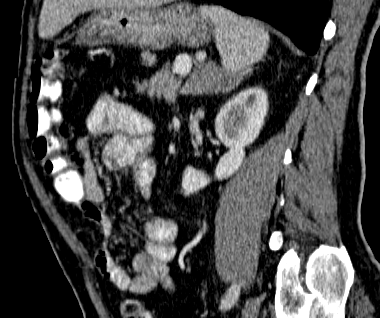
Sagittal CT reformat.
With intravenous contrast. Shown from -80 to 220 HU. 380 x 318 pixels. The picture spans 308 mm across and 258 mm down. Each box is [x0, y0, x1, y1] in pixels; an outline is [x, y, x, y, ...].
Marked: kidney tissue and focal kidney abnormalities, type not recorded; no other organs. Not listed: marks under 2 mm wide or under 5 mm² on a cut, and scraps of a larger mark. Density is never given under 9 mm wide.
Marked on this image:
Left kidney tissue: in two parts, outline [186, 167, 195, 167, 197, 170, 201, 170, 207, 174, 210, 178, 210, 181, 207, 185, 200, 189, 198, 192, 194, 192, 189, 196, 185, 196, 183, 190, 181, 188, 181, 182, 183, 180, 184, 170] and outline [248, 87, 263, 87, 265, 89, 265, 91, 268, 94, 269, 103, 267, 116, 265, 118, 264, 124, 258, 137, 256, 137, 252, 144, 250, 144, 244, 150, 244, 159, 238, 170, 227, 178, 217, 179, 215, 177, 216, 167, 221, 157, 226, 153, 228, 149, 222, 144, 216, 135, 216, 117, 221, 107, 227, 100].
7 x 5 mm lesion of the left kidney, upper pole, at [247, 93, 257, 103].